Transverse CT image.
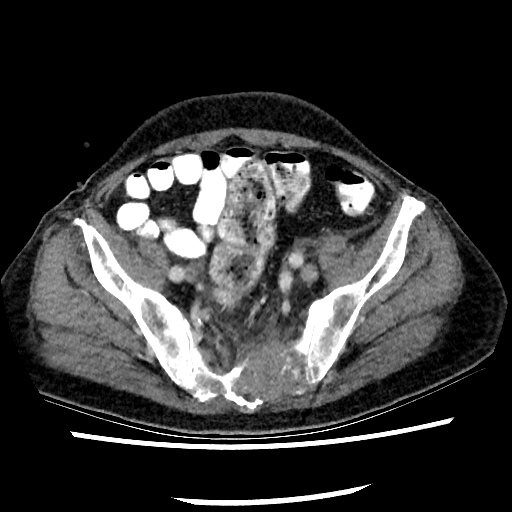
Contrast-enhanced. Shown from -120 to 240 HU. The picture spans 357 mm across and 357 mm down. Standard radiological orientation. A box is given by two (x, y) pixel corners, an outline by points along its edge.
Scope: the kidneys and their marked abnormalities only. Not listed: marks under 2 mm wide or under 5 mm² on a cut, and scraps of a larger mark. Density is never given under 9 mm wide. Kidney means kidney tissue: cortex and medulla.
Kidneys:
The slice lies below the level of the kidneys, by about 5 cm; no kidney tissue is cut.